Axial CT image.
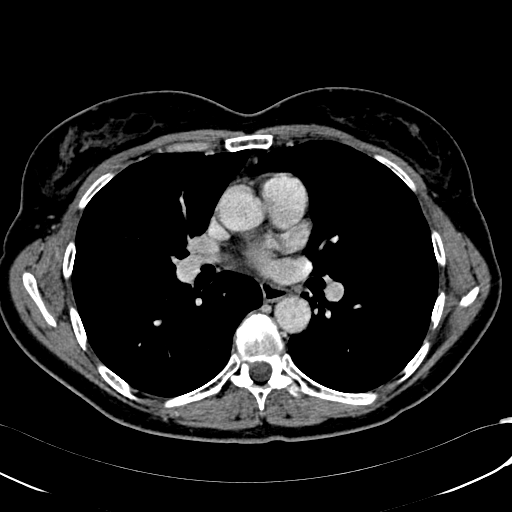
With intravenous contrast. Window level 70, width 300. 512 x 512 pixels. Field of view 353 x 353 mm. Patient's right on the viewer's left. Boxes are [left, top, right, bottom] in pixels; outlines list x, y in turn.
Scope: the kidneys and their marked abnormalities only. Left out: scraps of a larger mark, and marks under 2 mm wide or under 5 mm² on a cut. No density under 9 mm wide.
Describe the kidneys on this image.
This slice is about 13 cm above the level of the kidneys and shows no kidney.